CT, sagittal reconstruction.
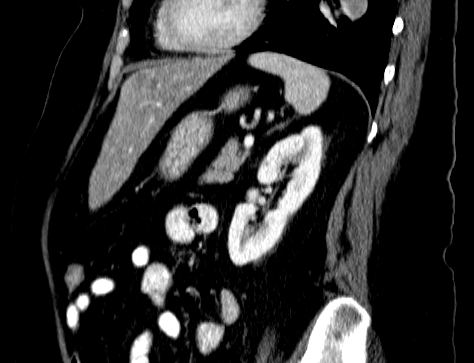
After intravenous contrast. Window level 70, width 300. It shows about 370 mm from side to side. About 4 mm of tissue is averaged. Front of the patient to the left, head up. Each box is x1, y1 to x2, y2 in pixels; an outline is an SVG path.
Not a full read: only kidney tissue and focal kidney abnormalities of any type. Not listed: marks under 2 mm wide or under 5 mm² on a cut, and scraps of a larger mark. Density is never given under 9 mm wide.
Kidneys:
Left kidney tissue: x1=226 y1=124 x2=325 y2=267.